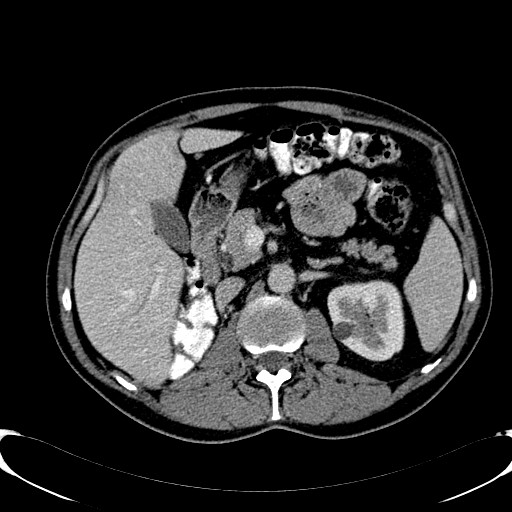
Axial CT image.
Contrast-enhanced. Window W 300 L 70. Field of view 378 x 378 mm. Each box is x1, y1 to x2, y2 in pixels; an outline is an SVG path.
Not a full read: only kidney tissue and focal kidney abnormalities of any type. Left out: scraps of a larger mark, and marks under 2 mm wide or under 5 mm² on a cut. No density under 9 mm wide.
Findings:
The right renal fossa holds no kidney. Left kidney tissue: outline M371 282L389 283L392 286L396 287L397 292L400 295L404 324L402 345L400 351H398L390 359L385 361H374L366 359L363 356L356 354L351 349H349L341 340L353 336L356 331V328L352 323L346 322L337 323L333 325L332 319L330 318L327 302L329 294L333 290L338 289L339 287L348 286L349 284H365Z, cut through its upper third.
| Finding and side | Description | Size on this cut | Attenuation | Position |
|---|---|---|---|---|
| abnormality, left kidney | medial part | 1.8 x 1.3 cm | average density 20 HU, hypodense to the adjacent parenchyma (90 HU) | x1=331 y1=321 x2=357 y2=341 |